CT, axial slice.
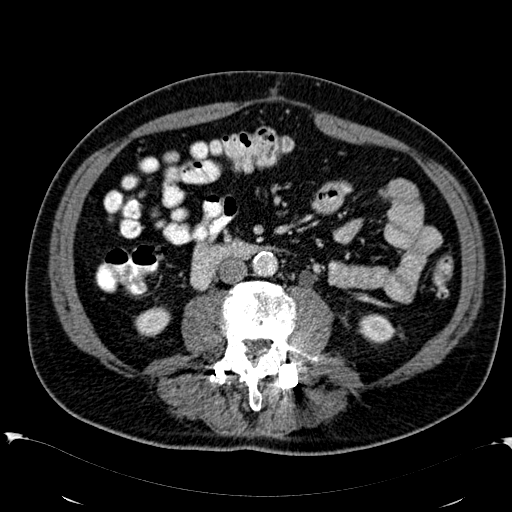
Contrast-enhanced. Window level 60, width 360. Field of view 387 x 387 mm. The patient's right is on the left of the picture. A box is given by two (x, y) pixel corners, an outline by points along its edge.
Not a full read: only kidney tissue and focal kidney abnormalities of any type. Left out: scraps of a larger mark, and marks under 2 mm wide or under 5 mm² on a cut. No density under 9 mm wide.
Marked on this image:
The right renal parenchyma is at (134, 306)-(171, 336), at the level of its lower pole. Left kidney (358, 312)-(396, 345), at the level of its lower pole.
No focal abnormality is recorded in either kidney on this cut.